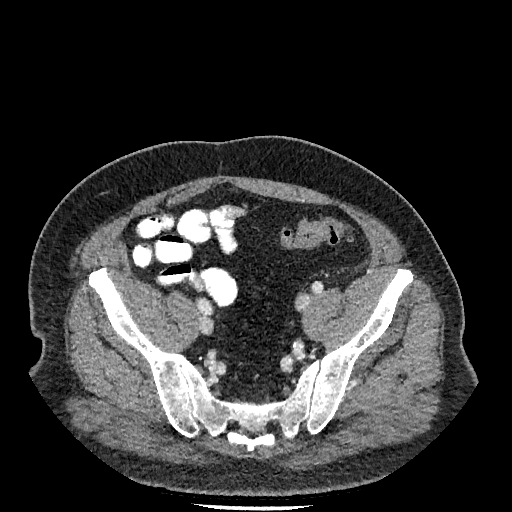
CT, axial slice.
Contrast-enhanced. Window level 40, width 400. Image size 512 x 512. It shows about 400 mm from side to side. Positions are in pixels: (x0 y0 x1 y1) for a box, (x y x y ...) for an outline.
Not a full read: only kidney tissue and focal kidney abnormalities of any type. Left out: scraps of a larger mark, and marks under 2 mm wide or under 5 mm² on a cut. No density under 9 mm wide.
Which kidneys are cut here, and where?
No kidney is on this slice, which lies about 9 cm below the level of the kidney.
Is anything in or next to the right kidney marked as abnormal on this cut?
No.
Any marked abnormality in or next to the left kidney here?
No.